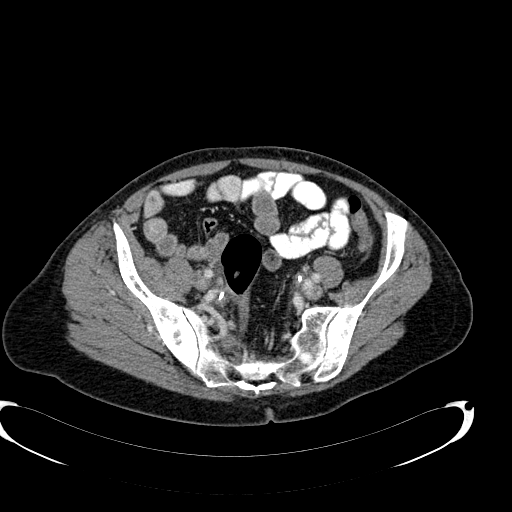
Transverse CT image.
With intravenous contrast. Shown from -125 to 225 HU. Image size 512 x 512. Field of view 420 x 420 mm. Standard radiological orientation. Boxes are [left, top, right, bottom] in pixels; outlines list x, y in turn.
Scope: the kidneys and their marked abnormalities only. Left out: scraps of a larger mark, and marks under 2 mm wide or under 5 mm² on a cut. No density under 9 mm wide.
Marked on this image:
No kidney is on this slice, which lies about 10 cm below the level of the kidneys.